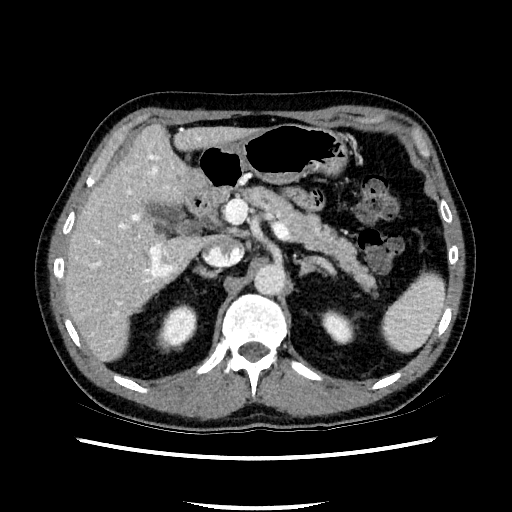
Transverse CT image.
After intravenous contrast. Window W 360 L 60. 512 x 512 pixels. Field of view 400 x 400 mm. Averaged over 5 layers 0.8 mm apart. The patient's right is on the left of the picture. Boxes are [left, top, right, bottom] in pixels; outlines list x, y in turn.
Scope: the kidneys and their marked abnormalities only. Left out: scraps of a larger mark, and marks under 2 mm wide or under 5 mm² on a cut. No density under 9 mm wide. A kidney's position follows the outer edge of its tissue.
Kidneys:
The right renal parenchyma is at [155, 305, 198, 348], at the level of its upper pole. Left kidney [321, 310, 354, 345]; the slice crosses its upper pole.
No focal abnormality is marked in either kidney on this image.